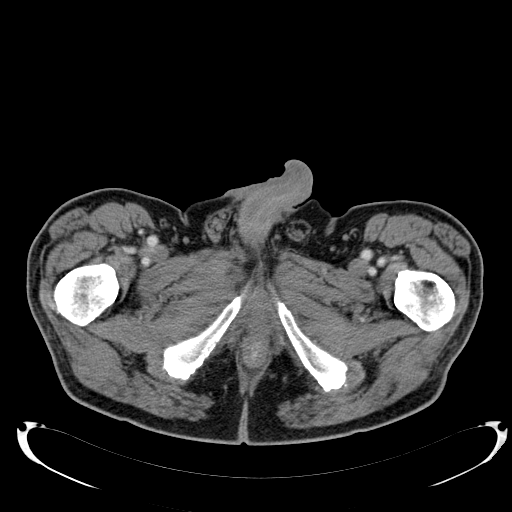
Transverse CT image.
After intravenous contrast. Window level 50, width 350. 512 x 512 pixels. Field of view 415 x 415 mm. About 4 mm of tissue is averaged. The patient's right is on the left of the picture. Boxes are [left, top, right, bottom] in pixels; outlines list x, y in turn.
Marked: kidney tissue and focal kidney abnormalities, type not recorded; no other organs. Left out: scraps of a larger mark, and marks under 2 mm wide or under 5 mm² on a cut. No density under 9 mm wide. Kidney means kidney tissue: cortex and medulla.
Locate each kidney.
No kidney is on this slice, which lies about 22 cm below the level of the kidneys.
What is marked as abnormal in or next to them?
None.